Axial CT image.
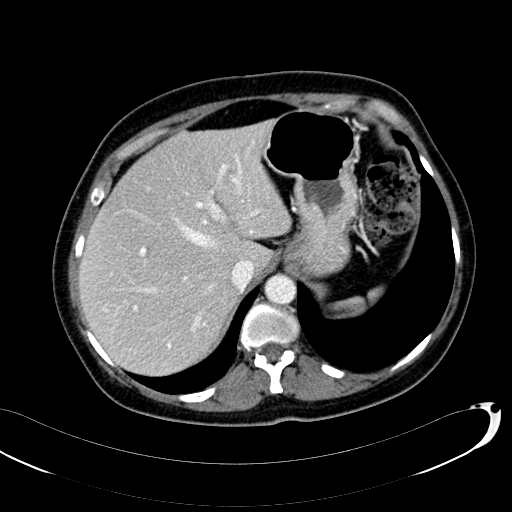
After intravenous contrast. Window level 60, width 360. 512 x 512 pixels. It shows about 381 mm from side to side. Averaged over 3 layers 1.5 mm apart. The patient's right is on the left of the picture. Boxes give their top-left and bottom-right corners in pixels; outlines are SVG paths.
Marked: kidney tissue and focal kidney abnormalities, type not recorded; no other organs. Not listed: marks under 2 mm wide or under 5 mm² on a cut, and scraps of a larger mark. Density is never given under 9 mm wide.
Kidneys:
The slice lies above the level of the kidneys, by about 4 cm; no kidney tissue is cut.